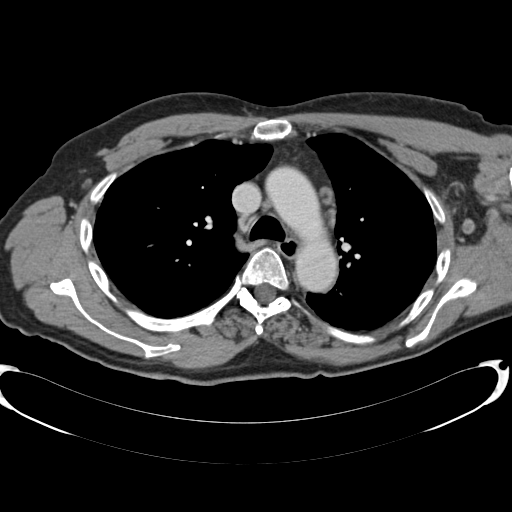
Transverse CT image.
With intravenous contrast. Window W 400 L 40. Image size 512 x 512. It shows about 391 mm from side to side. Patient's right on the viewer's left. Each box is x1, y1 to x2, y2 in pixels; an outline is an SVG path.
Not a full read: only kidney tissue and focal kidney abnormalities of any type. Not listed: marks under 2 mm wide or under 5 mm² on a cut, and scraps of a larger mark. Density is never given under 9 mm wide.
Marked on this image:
This slice is about 20 cm above the level of the kidneys and shows no kidney.